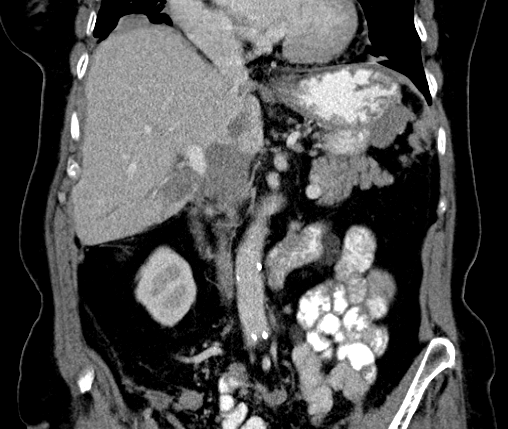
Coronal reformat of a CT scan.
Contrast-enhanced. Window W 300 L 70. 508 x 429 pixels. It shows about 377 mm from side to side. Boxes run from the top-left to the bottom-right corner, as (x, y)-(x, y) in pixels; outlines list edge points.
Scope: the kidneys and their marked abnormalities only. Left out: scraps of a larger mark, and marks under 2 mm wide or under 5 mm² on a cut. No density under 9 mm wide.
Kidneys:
Right kidney tissue: outline (162, 247) (167, 247) (173, 250) (190, 266) (195, 282) (195, 299) (184, 316) (174, 326) (163, 325) (155, 319) (148, 309) (139, 301) (139, 297) (137, 295) (139, 289) (139, 273) (142, 271) (144, 264) (150, 261) (152, 254). No left kidney on this image.
No focal abnormality is marked in the right kidney on this image.